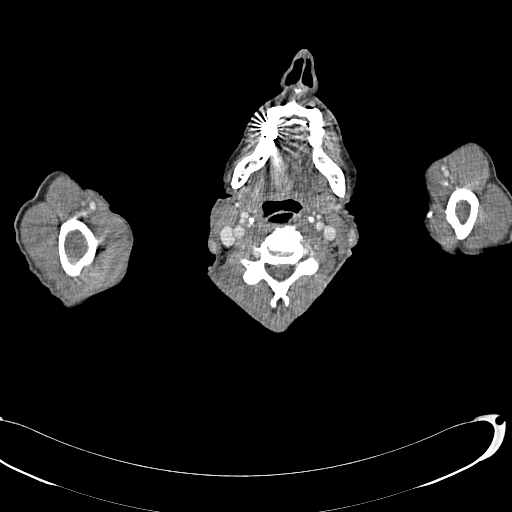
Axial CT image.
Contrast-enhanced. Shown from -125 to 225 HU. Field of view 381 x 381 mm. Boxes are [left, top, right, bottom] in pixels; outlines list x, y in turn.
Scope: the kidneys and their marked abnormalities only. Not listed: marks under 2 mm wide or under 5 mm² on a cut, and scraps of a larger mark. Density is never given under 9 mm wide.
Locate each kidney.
No kidney is on this slice, which lies about 38 cm above the level of the kidney.
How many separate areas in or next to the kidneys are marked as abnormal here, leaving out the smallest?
None.